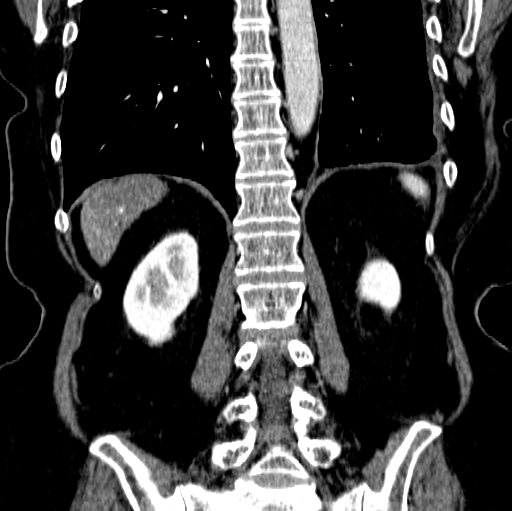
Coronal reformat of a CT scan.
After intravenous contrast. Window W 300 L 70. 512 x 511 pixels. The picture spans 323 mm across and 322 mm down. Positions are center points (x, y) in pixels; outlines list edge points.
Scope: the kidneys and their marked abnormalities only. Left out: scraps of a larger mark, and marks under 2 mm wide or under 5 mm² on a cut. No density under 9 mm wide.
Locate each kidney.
Right kidney tissue: outline (174, 233) (186, 233) (188, 235) (191, 235) (196, 241) (198, 252) (198, 271) (196, 284) (198, 289) (194, 296) (186, 304) (183, 312) (172, 322) (170, 328) (163, 333) (163, 339) (153, 340) (152, 338) (148, 338) (131, 325) (123, 306) (123, 297) (127, 289) (127, 286) (132, 279) (136, 269) (143, 262) (144, 258) (164, 238) (167, 238). Left kidney tissue: outline (372, 262) (388, 262) (393, 266) (396, 272) (399, 283) (399, 295) (397, 304) (394, 307) (387, 307) (384, 304) (382, 304) (380, 300) (375, 300) (371, 297) (362, 297) (360, 294) (360, 288) (362, 286) (364, 274) (368, 272) (368, 265).
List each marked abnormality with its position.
No focal abnormality is marked in either kidney on this image.